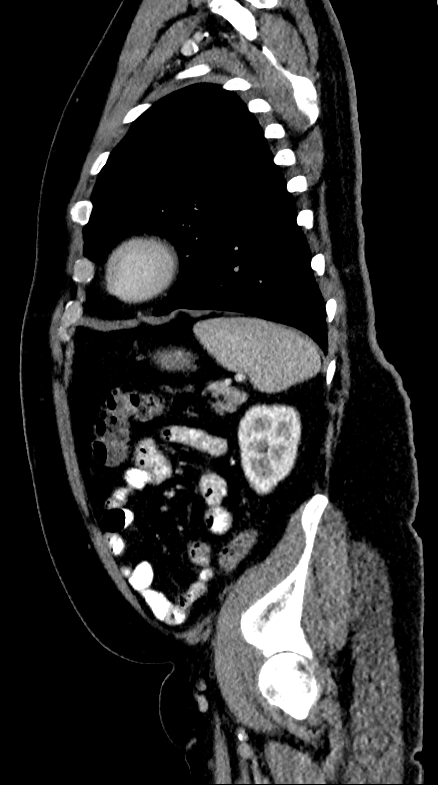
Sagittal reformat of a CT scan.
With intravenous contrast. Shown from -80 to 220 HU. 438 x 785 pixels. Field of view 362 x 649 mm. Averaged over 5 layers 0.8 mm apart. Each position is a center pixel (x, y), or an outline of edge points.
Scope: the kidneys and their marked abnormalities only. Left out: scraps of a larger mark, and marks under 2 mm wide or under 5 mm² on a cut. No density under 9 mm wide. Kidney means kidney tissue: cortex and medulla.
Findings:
Left kidney tissue: outline (256, 405) (291, 406) (299, 413) (301, 421) (301, 440) (299, 445) (299, 453) (294, 468) (290, 474) (271, 493) (264, 495) (255, 492) (250, 486) (244, 474) (241, 460) (241, 447) (238, 437) (238, 430) (242, 418) (251, 407).
The left kidney shows no marked abnormality here.